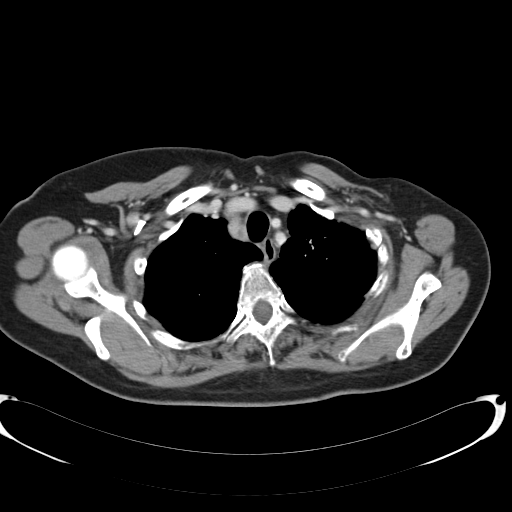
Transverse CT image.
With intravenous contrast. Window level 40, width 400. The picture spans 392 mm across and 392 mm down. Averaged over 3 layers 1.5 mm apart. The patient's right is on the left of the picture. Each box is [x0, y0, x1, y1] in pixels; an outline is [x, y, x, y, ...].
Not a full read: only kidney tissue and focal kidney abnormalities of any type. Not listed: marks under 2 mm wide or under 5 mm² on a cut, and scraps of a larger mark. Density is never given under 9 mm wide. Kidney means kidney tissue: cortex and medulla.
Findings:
The slice lies above the level of the kidneys, by roughly 22 cm; no kidney tissue is cut.